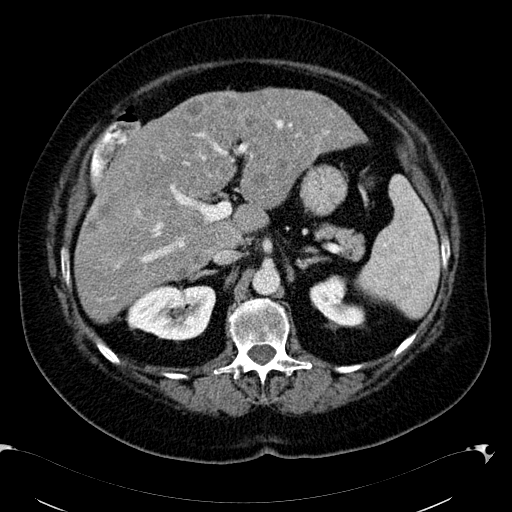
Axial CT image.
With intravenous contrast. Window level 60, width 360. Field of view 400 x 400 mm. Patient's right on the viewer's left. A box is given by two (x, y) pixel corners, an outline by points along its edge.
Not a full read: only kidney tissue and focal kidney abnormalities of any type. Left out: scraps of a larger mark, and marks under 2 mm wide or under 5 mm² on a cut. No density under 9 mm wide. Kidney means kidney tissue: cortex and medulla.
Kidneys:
Right kidney (127, 284)-(218, 342). Left kidney tissue: (309, 277)-(364, 328); the slice crosses its upper pole.
No abnormality is recorded in either kidney on this cut.